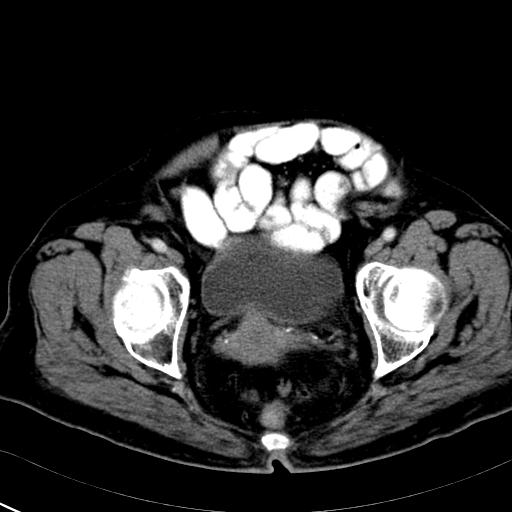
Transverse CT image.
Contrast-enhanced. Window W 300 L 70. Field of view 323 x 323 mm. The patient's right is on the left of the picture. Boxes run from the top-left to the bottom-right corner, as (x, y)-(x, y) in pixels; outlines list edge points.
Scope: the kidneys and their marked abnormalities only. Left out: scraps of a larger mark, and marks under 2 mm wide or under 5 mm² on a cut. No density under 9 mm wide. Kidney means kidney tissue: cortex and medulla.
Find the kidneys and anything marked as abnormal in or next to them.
This slice is about 15 cm below the level of the kidneys and shows no kidney.